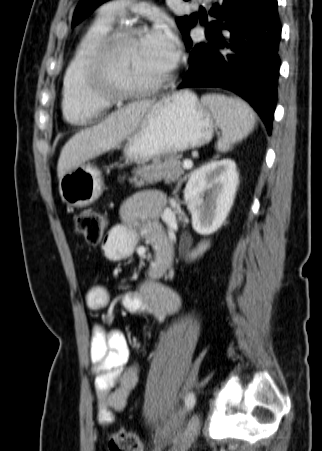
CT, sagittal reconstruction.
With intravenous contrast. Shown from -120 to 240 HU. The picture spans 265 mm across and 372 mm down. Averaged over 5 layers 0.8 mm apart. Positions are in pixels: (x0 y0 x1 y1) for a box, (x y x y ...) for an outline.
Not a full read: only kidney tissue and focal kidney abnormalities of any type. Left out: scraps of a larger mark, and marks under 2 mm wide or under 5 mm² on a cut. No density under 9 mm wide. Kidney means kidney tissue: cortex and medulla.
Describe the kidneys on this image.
Left kidney tissue: in two parts, outline (224 158 231 158 237 166 238 171 238 186 237 191 235 193 233 204 227 219 221 228 212 235 200 235 193 229 192 217 184 202 184 191 187 186 189 177 195 169 197 169 199 166 202 166 207 162 215 162) and (187 240 210 261).
No focal lesion is recorded in the left kidney on this cut.